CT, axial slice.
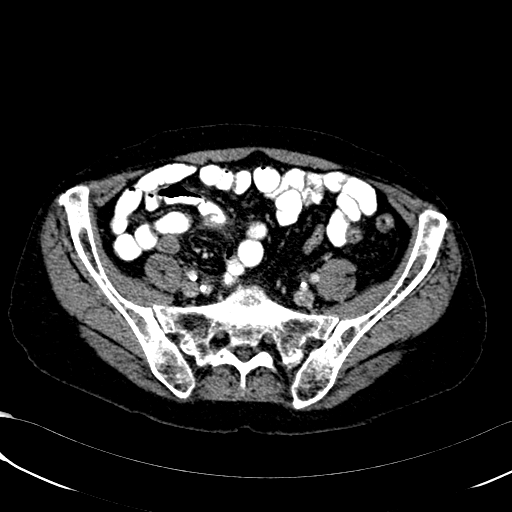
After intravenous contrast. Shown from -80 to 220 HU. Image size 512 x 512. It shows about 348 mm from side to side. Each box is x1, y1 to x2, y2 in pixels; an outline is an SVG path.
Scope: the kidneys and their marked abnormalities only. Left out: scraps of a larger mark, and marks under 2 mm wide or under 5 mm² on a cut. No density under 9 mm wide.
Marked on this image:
The slice lies below the level of the kidneys, by roughly 6 cm; no kidney tissue is cut.